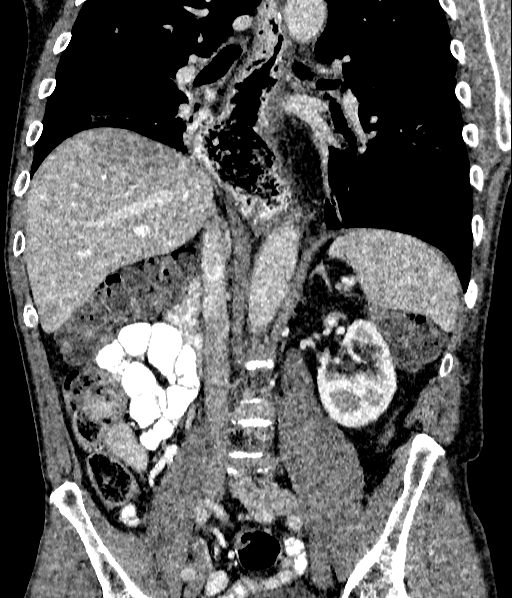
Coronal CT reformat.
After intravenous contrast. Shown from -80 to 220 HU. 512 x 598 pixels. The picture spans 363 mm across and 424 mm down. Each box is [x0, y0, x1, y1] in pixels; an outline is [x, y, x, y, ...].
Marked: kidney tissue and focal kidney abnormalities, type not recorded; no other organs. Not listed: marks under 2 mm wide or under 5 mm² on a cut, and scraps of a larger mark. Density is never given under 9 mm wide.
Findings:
The right kidney is not seen on this cut. Left kidney tissue: in two parts, outline [358, 319, 366, 319, 374, 327, 386, 344, 396, 372, 396, 389, 394, 396, 391, 399, 391, 402, 388, 405, 388, 407, 375, 421, 368, 425, 363, 425, 359, 427, 348, 427, 340, 425, 324, 408, 322, 401, 320, 399, 317, 383, 317, 371, 323, 359, 326, 359, 329, 362, 330, 368, 332, 370, 337, 370, 341, 374, 348, 376, 351, 375, 355, 370, 370, 370, 374, 366, 373, 353, 367, 346, 362, 345, 357, 347, 353, 351, 344, 343, 345, 335, 348, 329, 353, 325, 354, 321] and [321, 312, 341, 327].
No focal abnormality is marked in the left kidney on this image.